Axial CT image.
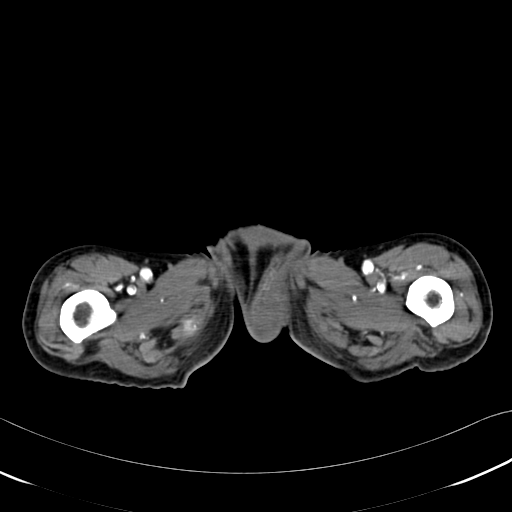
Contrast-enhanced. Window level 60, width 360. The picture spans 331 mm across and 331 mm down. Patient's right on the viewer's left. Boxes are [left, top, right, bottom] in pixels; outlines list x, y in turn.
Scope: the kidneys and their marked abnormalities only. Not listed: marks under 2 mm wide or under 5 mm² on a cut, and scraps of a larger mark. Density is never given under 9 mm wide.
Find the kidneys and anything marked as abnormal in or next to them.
The slice lies below the level of the kidneys, by roughly 27 cm; no kidney tissue is cut.